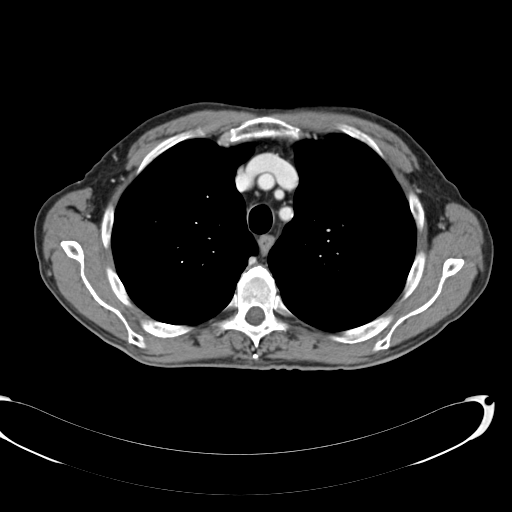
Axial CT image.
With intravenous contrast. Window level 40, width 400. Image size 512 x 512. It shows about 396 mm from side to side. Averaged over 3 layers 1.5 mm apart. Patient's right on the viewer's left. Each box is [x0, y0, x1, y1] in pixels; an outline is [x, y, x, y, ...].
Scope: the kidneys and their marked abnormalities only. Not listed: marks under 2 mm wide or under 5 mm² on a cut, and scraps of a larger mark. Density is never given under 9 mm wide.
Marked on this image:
This slice is roughly 20 cm above the level of the kidney and shows no kidney.